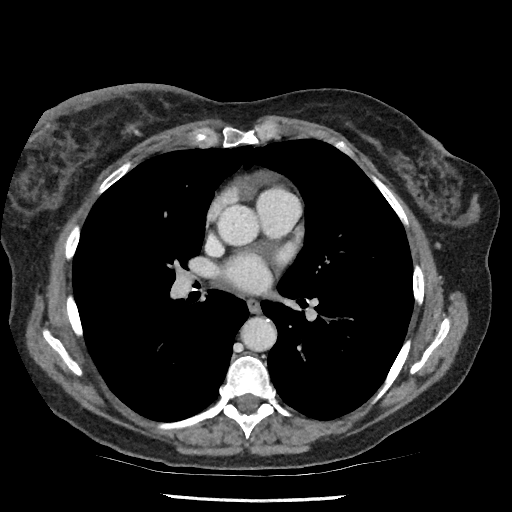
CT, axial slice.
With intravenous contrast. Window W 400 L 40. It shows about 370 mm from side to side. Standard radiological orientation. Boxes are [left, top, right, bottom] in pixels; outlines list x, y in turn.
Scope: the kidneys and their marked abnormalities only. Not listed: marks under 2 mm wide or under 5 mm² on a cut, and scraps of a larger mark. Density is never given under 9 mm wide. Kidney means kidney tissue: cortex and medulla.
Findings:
No kidney is on this slice, which lies about 13 cm above the level of the kidneys.